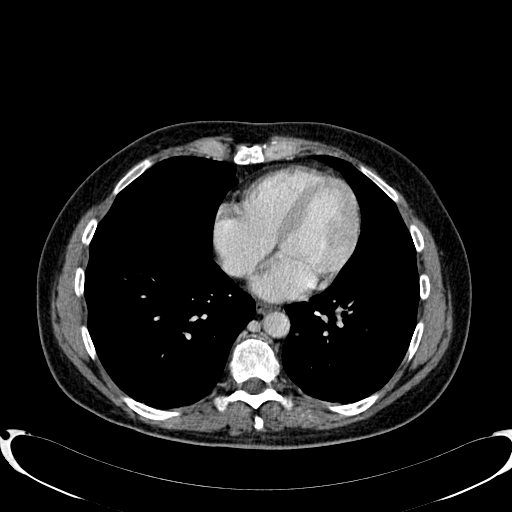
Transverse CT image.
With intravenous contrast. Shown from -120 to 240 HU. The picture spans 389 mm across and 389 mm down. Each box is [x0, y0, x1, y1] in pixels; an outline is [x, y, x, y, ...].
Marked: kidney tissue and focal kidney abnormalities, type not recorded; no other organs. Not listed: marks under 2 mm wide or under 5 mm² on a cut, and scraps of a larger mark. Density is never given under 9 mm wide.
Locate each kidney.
The slice lies above the level of the kidneys, by about 8 cm; no kidney tissue is cut.
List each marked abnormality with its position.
None.